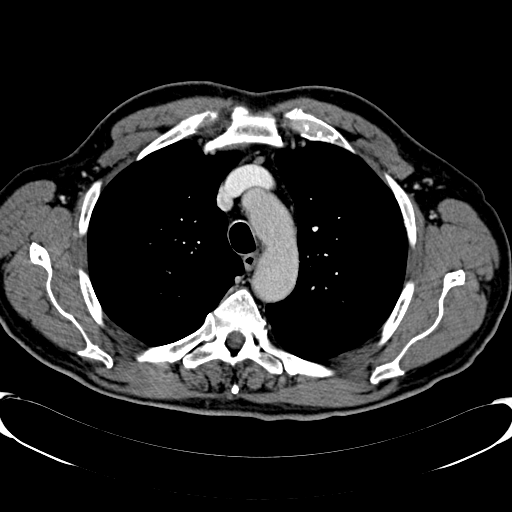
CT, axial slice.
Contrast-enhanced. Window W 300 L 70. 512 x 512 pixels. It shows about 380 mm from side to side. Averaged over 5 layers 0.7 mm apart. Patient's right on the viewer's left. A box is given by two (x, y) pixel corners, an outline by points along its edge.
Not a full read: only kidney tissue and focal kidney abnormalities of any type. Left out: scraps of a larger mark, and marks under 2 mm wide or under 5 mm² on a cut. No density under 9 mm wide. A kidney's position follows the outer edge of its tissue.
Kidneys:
This slice is about 21 cm above the level of the kidneys and shows no kidney.